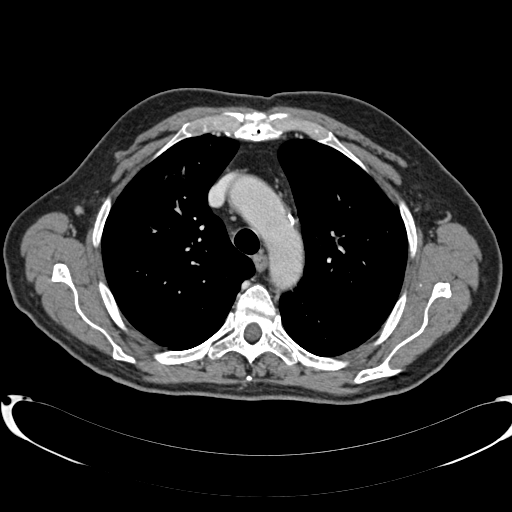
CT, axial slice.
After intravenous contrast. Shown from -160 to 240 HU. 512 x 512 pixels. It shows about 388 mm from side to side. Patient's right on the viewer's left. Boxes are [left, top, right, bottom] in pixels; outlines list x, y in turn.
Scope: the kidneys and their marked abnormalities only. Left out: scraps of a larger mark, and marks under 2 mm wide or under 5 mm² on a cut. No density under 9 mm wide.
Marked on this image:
The slice lies above the level of the kidneys, by about 22 cm; no kidney tissue is cut.